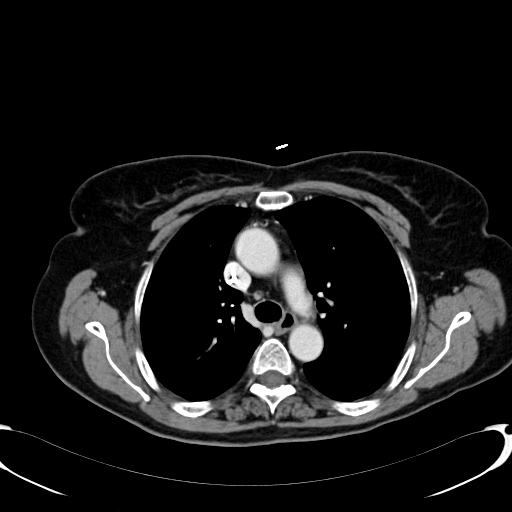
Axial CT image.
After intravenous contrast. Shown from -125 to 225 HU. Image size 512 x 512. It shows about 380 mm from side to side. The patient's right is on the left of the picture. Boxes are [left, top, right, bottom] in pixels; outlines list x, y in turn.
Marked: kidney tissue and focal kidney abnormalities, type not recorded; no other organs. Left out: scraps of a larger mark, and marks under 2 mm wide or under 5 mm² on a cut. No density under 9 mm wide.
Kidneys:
This slice is about 17 cm above the level of the kidneys and shows no kidney.